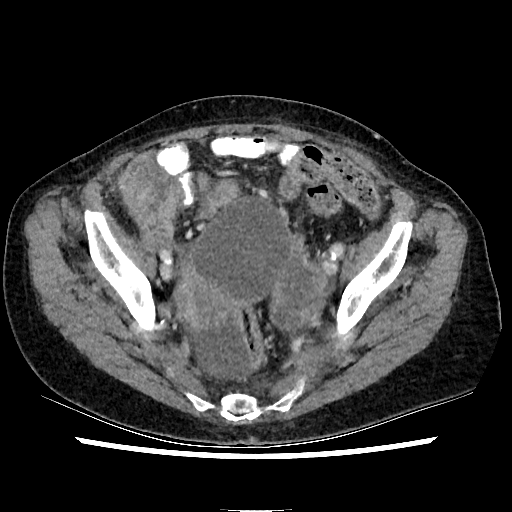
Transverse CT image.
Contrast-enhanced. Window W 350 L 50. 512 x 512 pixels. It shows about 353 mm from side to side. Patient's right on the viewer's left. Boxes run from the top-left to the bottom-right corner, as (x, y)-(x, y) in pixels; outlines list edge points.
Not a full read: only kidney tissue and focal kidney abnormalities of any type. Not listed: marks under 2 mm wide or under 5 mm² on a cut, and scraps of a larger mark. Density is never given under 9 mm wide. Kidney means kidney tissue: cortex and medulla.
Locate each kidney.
This slice is roughly 10 cm below the level of the kidneys and shows no kidney.
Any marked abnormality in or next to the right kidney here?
No.
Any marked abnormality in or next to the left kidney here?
No.